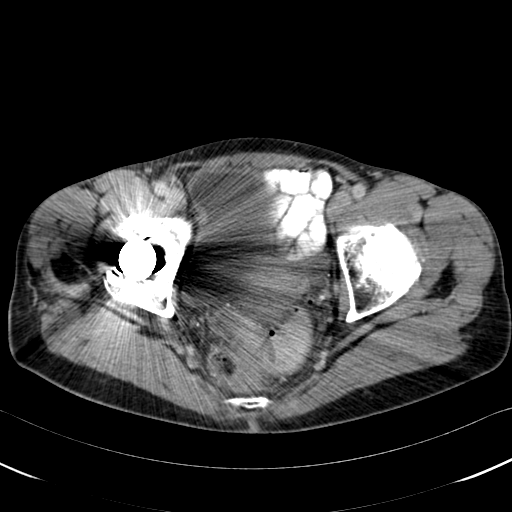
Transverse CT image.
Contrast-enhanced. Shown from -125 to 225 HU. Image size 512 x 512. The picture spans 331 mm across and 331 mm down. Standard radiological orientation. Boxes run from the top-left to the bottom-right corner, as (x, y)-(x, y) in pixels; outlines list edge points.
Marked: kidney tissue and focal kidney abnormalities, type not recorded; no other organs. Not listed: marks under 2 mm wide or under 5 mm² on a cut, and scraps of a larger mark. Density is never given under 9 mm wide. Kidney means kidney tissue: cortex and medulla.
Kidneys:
No kidney is on this slice, which lies roughly 9 cm below the level of the kidneys.